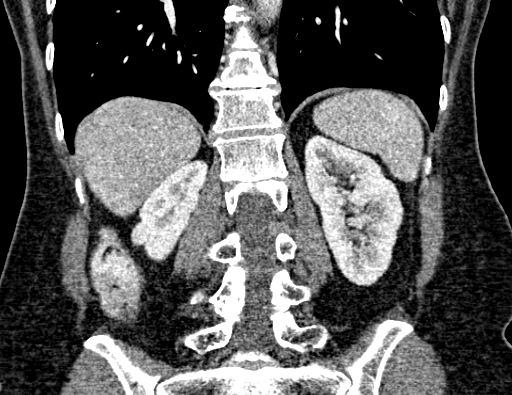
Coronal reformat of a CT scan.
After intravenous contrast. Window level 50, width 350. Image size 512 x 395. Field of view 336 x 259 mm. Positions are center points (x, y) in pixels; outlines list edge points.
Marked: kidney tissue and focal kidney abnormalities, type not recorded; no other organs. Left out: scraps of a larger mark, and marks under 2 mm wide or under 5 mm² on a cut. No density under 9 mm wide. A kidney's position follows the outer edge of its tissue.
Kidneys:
Right kidney tissue: outline (194, 160) (204, 160) (207, 163) (208, 169) (203, 189) (194, 207) (194, 211) (185, 225) (175, 246) (171, 250) (169, 256) (165, 260) (153, 260) (151, 256) (147, 253) (148, 249) (146, 246) (143, 244) (140, 246) (133, 246) (131, 241) (132, 231) (141, 220) (140, 215) (145, 201) (160, 183) (168, 175) (174, 173) (182, 166). Left kidney tissue: outline (316, 135) (333, 140) (343, 146) (365, 154) (373, 159) (380, 167) (380, 170) (386, 173) (388, 179) (398, 190) (400, 203) (403, 208) (403, 217) (401, 226) (396, 235) (396, 244) (392, 249) (391, 261) (385, 272) (376, 281) (367, 286) (361, 286) (352, 282) (340, 268) (324, 233) (324, 219) (320, 208) (312, 199) (309, 186) (306, 182) (305, 146) (309, 140).
No abnormality is recorded in either kidney on this cut.